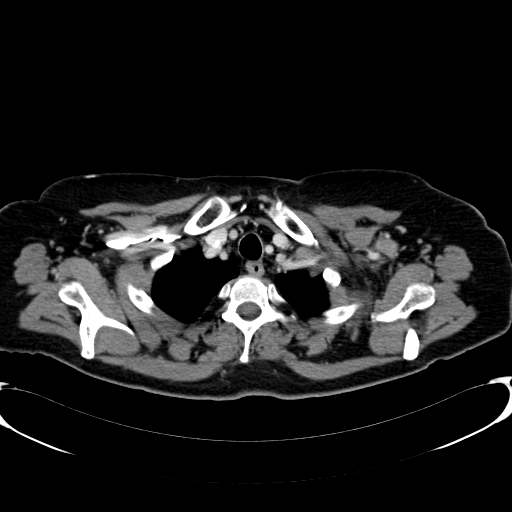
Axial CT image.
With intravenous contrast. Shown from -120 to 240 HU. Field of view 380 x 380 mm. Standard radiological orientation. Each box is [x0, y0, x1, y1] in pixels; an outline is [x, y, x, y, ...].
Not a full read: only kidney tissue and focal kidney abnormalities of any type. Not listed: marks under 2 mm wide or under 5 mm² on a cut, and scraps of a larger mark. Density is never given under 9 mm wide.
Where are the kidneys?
The slice lies above the level of the kidney, by roughly 25 cm; no kidney tissue is cut.
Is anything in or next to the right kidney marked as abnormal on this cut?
No.
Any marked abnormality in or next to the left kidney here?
No.